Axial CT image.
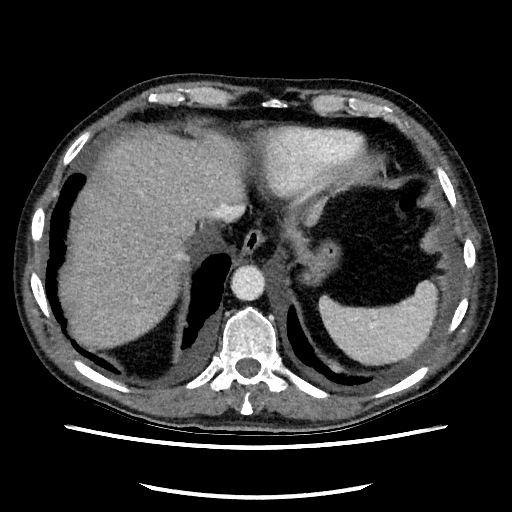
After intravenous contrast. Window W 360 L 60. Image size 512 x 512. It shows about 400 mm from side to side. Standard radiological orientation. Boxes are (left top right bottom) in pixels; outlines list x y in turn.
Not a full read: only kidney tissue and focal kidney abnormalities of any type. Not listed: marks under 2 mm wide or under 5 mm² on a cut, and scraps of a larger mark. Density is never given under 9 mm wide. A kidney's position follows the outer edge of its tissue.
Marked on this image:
The slice lies above the level of the kidneys, by about 3 cm; no kidney tissue is cut.